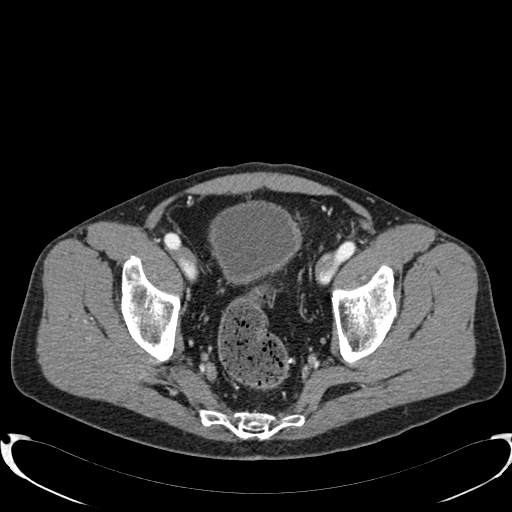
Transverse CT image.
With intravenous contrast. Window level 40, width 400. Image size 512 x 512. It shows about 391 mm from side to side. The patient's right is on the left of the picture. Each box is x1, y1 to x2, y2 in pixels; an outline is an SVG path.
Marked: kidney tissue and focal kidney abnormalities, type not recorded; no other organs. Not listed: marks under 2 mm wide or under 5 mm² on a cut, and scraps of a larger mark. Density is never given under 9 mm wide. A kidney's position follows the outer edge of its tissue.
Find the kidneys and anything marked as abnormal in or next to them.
No kidney is on this slice, which lies about 12 cm below the level of the kidney.